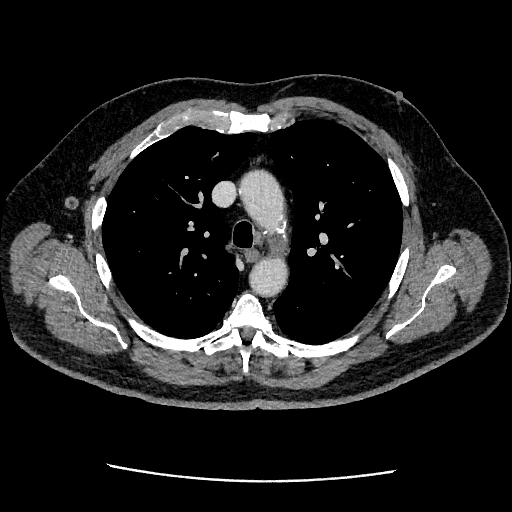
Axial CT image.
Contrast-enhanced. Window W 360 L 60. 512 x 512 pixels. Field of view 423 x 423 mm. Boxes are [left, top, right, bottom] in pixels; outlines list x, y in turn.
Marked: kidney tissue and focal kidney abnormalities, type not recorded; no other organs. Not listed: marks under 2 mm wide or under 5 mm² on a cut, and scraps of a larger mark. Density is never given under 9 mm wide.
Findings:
No kidney is on this slice, which lies about 19 cm above the level of the kidneys.